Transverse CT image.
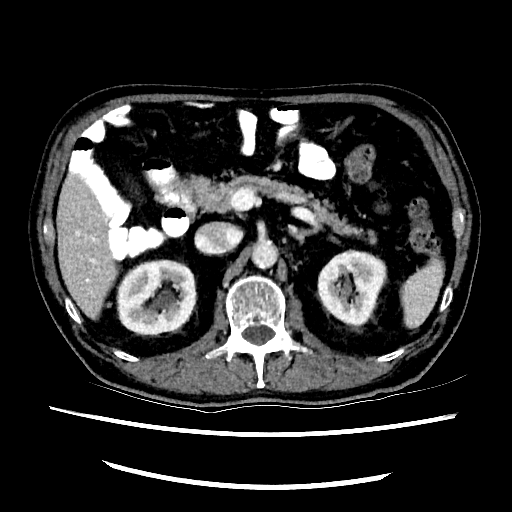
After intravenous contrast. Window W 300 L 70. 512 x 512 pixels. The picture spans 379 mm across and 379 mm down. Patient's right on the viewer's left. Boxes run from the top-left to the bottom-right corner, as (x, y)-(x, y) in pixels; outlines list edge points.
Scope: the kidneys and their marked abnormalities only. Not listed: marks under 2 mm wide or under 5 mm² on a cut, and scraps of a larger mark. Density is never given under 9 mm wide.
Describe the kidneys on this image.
The right renal parenchyma is at (116, 258)-(198, 337); the slice crosses its upper pole. Left kidney tissue: (316, 249)-(388, 328), at the level of its upper pole.
No abnormality is recorded in either kidney on this cut.